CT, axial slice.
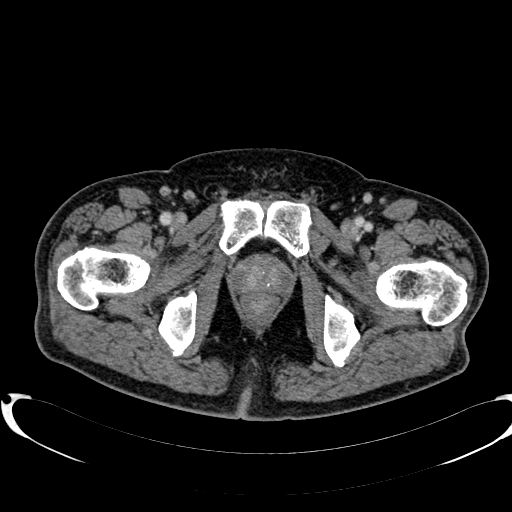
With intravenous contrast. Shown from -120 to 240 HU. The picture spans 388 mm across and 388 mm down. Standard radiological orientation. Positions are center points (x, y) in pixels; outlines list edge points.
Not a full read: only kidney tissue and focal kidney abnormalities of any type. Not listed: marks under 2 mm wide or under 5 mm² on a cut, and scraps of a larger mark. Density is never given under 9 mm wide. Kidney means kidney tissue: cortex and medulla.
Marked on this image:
The slice lies below the level of the kidneys, by roughly 18 cm; no kidney tissue is cut.